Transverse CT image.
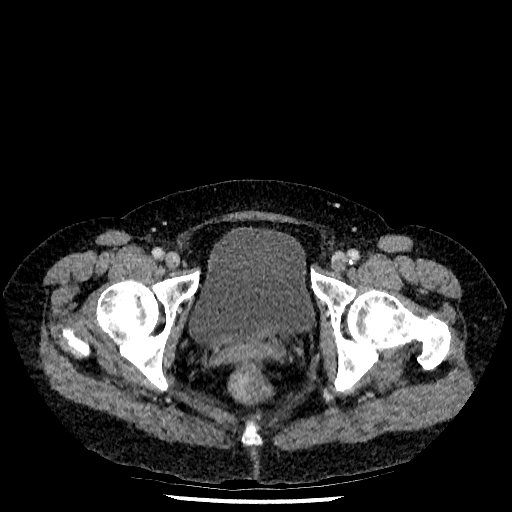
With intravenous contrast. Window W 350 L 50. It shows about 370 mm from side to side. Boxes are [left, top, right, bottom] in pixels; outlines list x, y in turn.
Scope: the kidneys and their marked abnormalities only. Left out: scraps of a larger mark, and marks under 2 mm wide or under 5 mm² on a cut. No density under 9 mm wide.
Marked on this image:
The slice lies below the level of the kidneys, by about 15 cm; no kidney tissue is cut.